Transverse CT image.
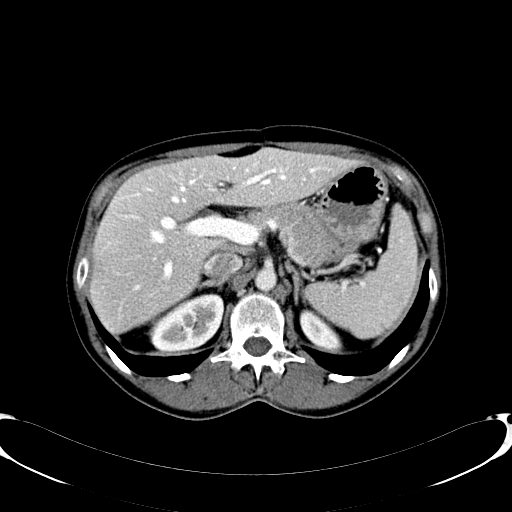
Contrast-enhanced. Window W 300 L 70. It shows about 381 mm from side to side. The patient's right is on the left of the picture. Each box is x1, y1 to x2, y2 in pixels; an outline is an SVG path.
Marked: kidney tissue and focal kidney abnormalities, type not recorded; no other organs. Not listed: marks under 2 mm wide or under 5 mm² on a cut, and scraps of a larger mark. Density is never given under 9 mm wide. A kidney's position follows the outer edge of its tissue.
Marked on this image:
Right kidney tissue: outline M202 296H218L221 300H224V313L222 321L215 335L200 347L189 349L188 351H160L153 344L152 341V332L155 325L159 322L161 318L166 316L172 310L178 308L180 305L184 304L185 302L193 300L194 298Z; the slice crosses its upper pole. Left kidney tissue: outline M302 312H312L316 314L336 333L341 343L339 351H328L327 349L318 347L312 341L308 339V337L305 335L301 328L300 318Z; the slice crosses its upper pole.
No lesion is recorded in either kidney on this cut.